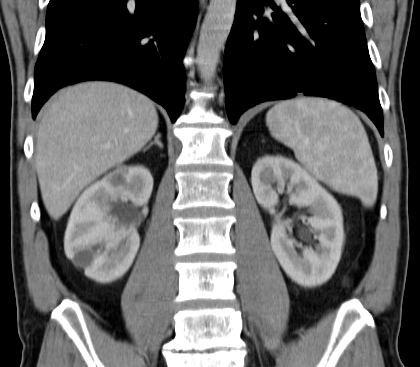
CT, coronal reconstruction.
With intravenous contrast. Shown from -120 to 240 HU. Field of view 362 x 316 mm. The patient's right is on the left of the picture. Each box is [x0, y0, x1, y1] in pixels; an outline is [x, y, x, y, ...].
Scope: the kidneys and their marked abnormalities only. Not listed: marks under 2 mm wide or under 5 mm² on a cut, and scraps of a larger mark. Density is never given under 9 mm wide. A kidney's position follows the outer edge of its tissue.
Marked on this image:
Right kidney tissue: outline [138, 165, 144, 166, 149, 169, 153, 179, 152, 193, 146, 206, 134, 207, 125, 197, 117, 197, 110, 204, 110, 209, 117, 218, 118, 225, 128, 226, 131, 223, 135, 224, 138, 230, 136, 256, 132, 261, 129, 269, 118, 280, 106, 284, 96, 282, 88, 277, 83, 269, 89, 264, 92, 257, 92, 254, 89, 250, 79, 252, 75, 257, 75, 263, 68, 259, 66, 255, 64, 241, 68, 219, 74, 204, 81, 194, 90, 185, 110, 174, 111, 183, 115, 186, 117, 186, 125, 180, 124, 173, 127, 174, 129, 172, 130, 166]. Left kidney [250, 153, 347, 290].
| Finding | Site and notes | Size | Density | Location |
|---|---|---|---|---|
| lesion, right kidney | lateral lower pole | 18 mm | average density 25 HU, lower than the kidney tissue beside it (about 105 HU) | [74, 249, 93, 269] |
| lesion, right kidney | - | 14 mm | about 40 HU inside, hypodense to the adjacent parenchyma (100 HU) | [108, 171, 126, 187] |
| lesion, right kidney | - | 10 mm | - | [117, 166, 130, 175] |
No focal abnormality is marked in the left kidney on this image.